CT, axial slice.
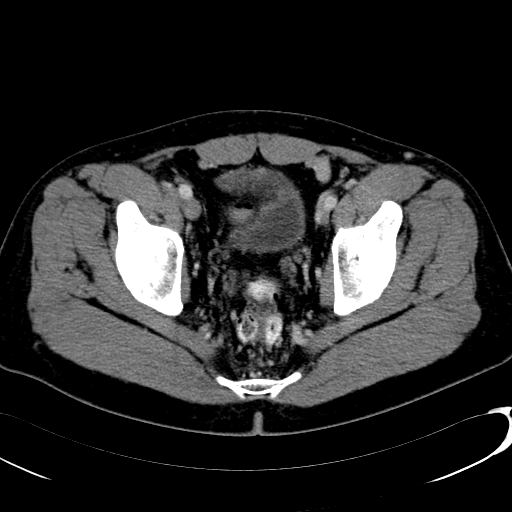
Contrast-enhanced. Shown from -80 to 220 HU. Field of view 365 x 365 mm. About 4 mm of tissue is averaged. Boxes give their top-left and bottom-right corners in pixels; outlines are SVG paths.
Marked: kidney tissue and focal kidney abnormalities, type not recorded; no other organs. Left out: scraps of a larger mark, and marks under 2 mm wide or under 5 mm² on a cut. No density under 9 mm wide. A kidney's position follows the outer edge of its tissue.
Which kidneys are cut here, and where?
This slice is roughly 16 cm below the level of the kidneys and shows no kidney.
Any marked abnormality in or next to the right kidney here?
No.
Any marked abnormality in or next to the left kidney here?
No.